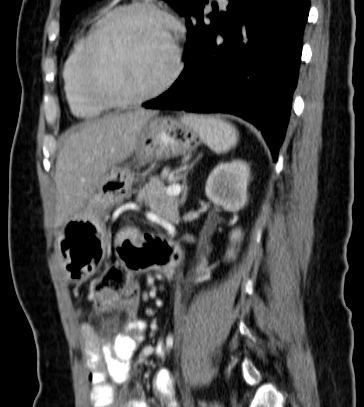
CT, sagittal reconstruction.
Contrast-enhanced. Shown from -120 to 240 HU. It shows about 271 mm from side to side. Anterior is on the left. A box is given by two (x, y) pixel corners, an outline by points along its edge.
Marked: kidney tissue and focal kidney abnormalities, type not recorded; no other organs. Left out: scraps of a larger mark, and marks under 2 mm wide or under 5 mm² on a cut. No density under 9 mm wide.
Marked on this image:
Left kidney tissue: in two parts, outline (236, 160) (244, 161) (247, 163) (250, 176) (248, 181) (247, 201) (242, 209) (236, 213) (232, 213) (220, 206) (214, 205) (212, 202) (209, 201) (205, 194) (205, 185) (209, 175) (218, 164) (222, 161) and (228, 227)-(243, 245).
No focal abnormality is marked in the left kidney on this image.